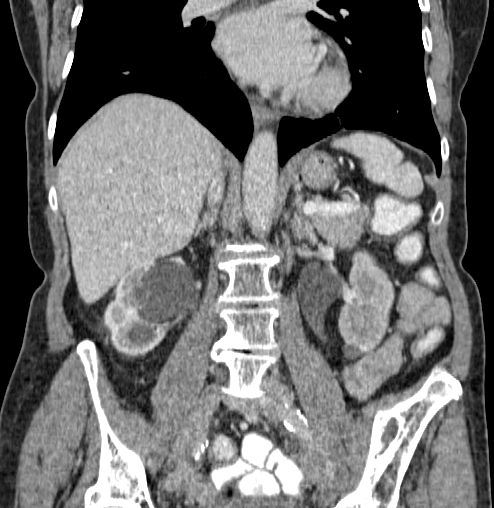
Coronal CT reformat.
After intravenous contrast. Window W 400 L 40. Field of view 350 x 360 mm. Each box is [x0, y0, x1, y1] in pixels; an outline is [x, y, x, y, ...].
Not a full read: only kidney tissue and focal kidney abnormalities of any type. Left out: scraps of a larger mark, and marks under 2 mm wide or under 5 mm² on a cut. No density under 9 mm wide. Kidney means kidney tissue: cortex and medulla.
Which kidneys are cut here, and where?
Right kidney tissue: outline [146, 260, 152, 261, 151, 266, 140, 280, 140, 285, 137, 289, 138, 292, 135, 293, 137, 294, 137, 300, 134, 302, 137, 303, 136, 311, 141, 314, 138, 322, 130, 333, 130, 334, 133, 338, 131, 339, 134, 341, 145, 341, 148, 337, 158, 332, 164, 332, 164, 340, 160, 341, 154, 349, 147, 351, 145, 355, 131, 355, 123, 351, 118, 351, 116, 347, 117, 346, 113, 342, 109, 326, 105, 323, 106, 311, 109, 306, 109, 303, 115, 297, 114, 294, 119, 280, 130, 269, 139, 264, 142, 264]. Left kidney tissue: outline [357, 252, 366, 252, 373, 256, 377, 263, 380, 265, 380, 267, 393, 282, 394, 286, 394, 303, 390, 312, 389, 329, 380, 343, 374, 349, 363, 354, 358, 347, 356, 347, 352, 343, 346, 343, 343, 340, 342, 335, 339, 332, 338, 324, 339, 314, 342, 310, 343, 305, 345, 303, 352, 302, 353, 297, 355, 295, 355, 292, 349, 283, 349, 273, 352, 268, 352, 257].
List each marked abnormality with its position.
- 14 by 12 mm lesion of the left kidney, medial lower pole, at [343, 342, 363, 361]; attenuation near 25 HU, lower than the kidney tissue beside it (about 105 HU).
No lesion is recorded in the right kidney on this cut.